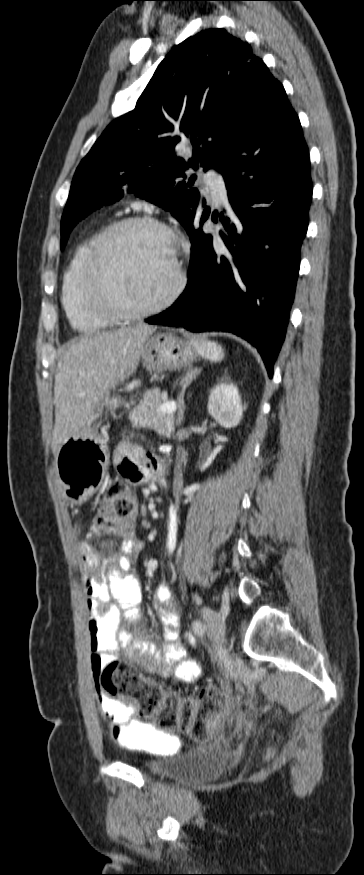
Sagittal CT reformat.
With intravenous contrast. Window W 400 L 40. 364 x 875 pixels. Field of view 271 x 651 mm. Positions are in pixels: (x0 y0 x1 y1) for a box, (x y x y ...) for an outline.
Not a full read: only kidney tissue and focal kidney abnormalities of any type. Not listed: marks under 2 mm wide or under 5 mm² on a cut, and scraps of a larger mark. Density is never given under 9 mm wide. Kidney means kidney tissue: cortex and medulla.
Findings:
Left kidney (206 379 245 431).
No focal lesion is recorded in the left kidney on this cut.